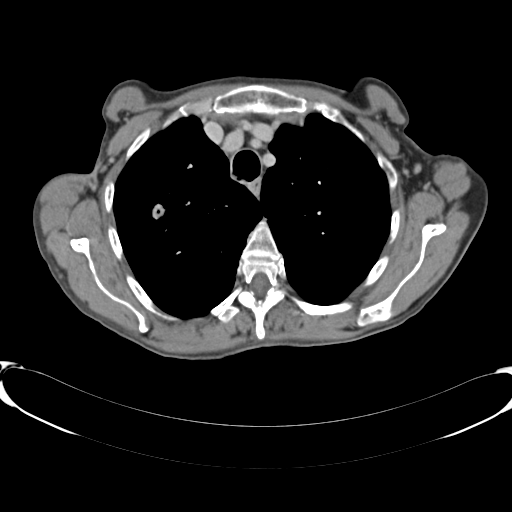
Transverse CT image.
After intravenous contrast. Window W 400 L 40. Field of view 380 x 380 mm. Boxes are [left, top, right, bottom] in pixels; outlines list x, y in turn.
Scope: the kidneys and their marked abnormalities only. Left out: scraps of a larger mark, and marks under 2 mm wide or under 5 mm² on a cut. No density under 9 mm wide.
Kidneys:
No kidney is on this slice, which lies about 18 cm above the level of the kidneys.